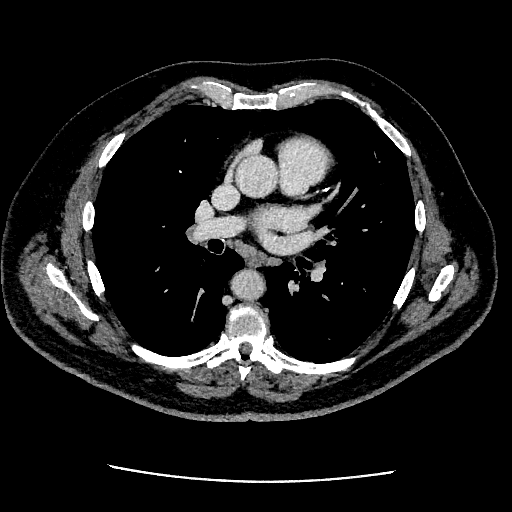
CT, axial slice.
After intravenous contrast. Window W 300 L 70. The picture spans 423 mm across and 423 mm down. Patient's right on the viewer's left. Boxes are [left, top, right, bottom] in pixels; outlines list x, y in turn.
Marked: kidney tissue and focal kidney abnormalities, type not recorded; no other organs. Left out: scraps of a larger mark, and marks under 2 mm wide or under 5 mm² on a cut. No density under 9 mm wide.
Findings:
The slice lies above the level of the kidneys, by about 14 cm; no kidney tissue is cut.